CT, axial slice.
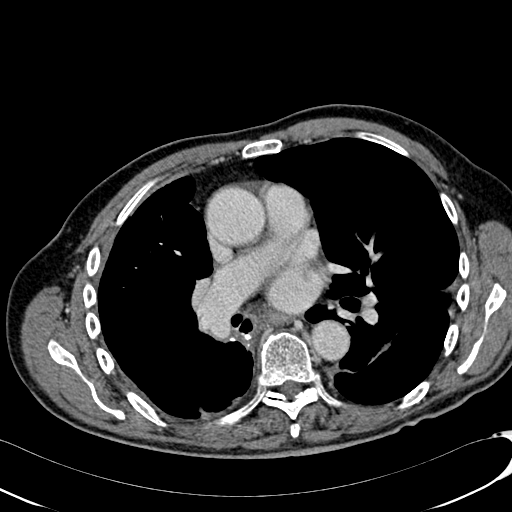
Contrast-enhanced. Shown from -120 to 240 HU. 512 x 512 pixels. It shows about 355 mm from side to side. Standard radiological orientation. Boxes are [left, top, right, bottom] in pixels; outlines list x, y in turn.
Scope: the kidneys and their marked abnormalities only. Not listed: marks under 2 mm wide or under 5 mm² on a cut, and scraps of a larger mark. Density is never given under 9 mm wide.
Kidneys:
No kidney is on this slice, which lies roughly 13 cm above the level of the kidneys.